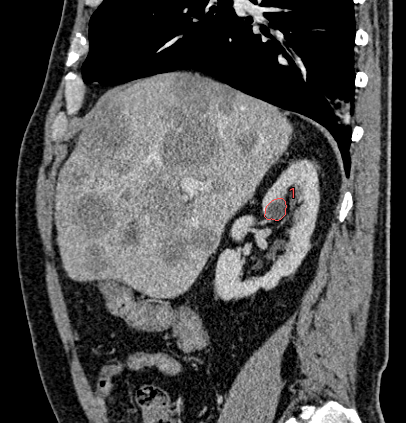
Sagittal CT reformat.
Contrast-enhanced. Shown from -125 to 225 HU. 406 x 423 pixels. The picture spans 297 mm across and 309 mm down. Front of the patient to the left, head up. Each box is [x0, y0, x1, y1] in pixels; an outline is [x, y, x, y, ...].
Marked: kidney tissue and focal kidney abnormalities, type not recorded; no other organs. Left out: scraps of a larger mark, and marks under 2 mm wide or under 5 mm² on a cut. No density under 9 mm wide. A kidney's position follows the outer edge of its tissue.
Right kidney tissue: in two parts, outline [302, 158, 306, 158, 311, 162, 315, 168, 317, 168, 319, 205, 316, 221, 314, 223, 314, 229, 312, 231, 310, 238, 308, 251, 301, 261, 300, 265, 291, 275, 280, 278, 272, 287, 259, 288, 253, 294, 241, 298, 225, 299, 220, 297, 215, 288, 216, 266, 219, 257, 226, 249, 240, 251, 240, 278, 243, 282, 249, 278, 261, 278, 270, 271, 279, 257, 285, 251, 286, 243, 290, 238, 290, 231, 294, 223, 294, 215, 299, 210, 296, 206, 299, 206, 301, 204, 291, 189, 287, 191, 286, 195, 282, 200, 273, 202, 268, 207, 267, 214, 264, 214, 263, 211, 263, 201, 268, 190, 286, 169, 295, 161, 300, 160] and outline [245, 216, 249, 216, 252, 218, 252, 223, 249, 227, 249, 231, 247, 233, 236, 237, 233, 233, 234, 225, 238, 220].
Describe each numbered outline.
1. The right kidney has a focal lesion of 17 x 12 mm, mean about 10 HU, near water density.